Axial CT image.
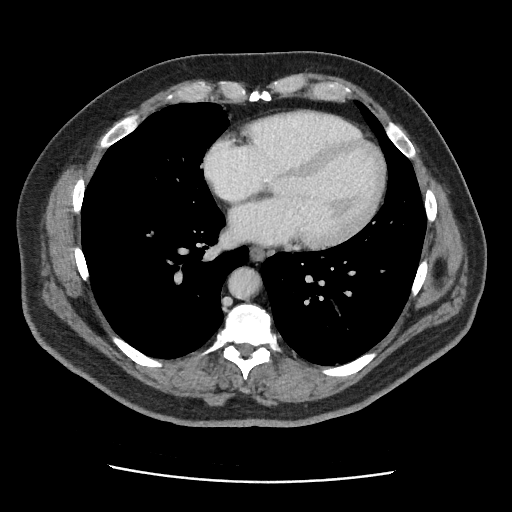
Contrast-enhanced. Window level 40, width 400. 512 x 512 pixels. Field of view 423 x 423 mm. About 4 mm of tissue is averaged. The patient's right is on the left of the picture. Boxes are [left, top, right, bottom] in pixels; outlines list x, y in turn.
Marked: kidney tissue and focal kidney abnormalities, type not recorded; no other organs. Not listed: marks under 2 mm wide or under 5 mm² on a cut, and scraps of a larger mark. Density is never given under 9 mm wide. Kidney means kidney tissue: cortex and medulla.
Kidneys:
No kidney is on this slice, which lies about 10 cm above the level of the kidneys.